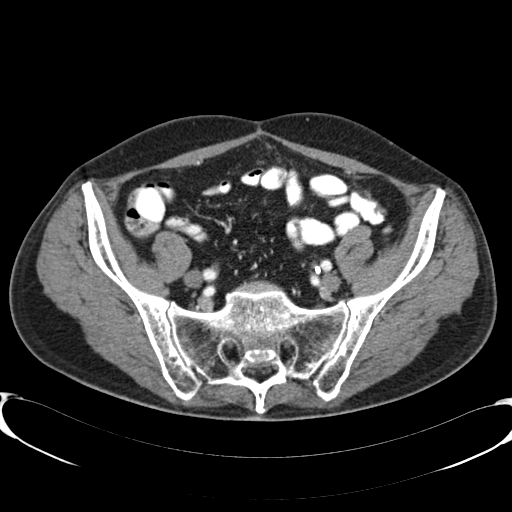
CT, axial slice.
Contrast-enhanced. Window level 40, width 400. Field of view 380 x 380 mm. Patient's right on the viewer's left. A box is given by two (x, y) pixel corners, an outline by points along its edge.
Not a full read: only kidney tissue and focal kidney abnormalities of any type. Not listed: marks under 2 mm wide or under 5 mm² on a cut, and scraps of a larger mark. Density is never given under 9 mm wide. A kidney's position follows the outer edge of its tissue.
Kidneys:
The slice lies below the level of the kidneys, by roughly 11 cm; no kidney tissue is cut.